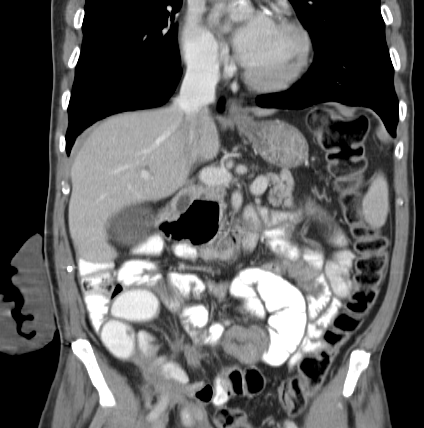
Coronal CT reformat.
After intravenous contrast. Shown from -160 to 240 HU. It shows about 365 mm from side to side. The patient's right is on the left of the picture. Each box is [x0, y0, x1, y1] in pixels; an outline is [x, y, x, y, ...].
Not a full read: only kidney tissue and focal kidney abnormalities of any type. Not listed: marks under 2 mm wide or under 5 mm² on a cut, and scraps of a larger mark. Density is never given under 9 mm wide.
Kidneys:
On the right, this cut meets only the focal abnormality; it joins the kidney tissue on other slices. No left kidney on this image.
| Finding | Site and notes | Size | Density | Location |
|---|---|---|---|---|
| focal abnormality, right kidney | - | 44 x 36 mm | average density 15 HU, near water density | outline [129, 204, 149, 206, 155, 212, 159, 219, 156, 226, 149, 233, 148, 237, 142, 243, 135, 247, 123, 246, 109, 233, 110, 217, 125, 209] |